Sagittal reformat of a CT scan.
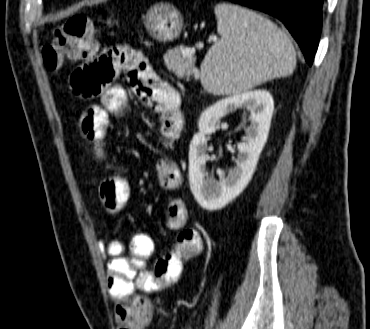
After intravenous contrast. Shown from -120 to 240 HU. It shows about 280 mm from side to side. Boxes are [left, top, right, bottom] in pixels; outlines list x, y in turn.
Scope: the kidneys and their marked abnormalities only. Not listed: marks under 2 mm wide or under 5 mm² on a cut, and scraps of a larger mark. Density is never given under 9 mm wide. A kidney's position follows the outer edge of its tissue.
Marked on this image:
The left renal parenchyma is at [187, 87, 276, 214].
The left kidney shows no marked focal abnormality here.